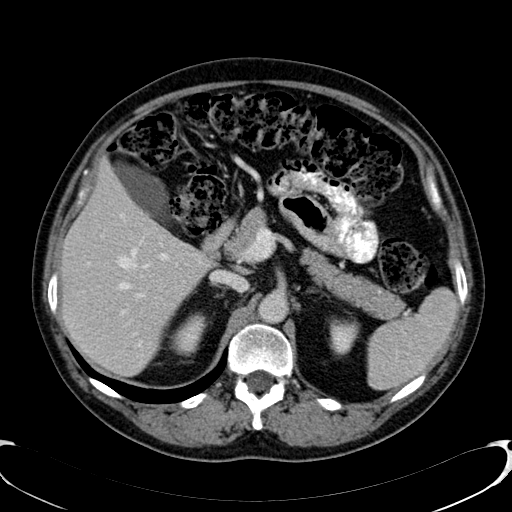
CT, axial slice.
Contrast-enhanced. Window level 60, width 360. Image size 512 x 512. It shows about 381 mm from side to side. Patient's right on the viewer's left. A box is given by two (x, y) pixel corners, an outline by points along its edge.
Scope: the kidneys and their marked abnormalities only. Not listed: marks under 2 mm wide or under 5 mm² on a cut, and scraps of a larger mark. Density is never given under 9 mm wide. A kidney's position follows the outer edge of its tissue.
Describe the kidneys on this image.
The right renal parenchyma is at (173, 315)-(206, 353); the slice crosses its upper pole. The left renal parenchyma is at (329, 321)-(358, 355); the slice crosses its upper pole.
No focal abnormality is recorded in either kidney on this cut.